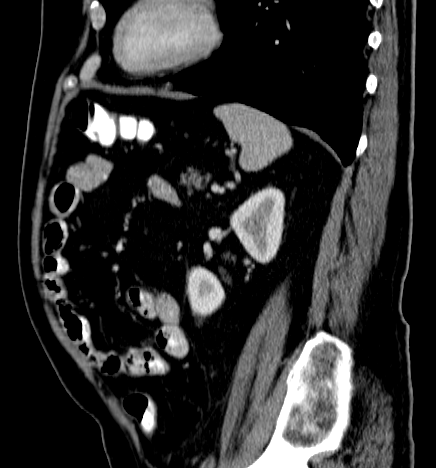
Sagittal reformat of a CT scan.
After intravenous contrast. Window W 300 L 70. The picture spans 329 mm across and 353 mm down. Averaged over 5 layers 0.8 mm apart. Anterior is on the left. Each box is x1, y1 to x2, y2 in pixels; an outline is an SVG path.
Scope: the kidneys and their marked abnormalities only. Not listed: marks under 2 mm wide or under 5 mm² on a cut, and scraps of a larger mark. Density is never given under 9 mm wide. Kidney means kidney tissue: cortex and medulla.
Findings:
Left kidney tissue: in two parts, outline M195 267H203L214 274L220 281L224 289L225 296L223 302L216 310L205 316L198 315L193 312L188 298V276L191 270Z and outline M269 186L278 188L284 195L285 202L283 230L281 242L276 255L269 262L259 263L253 259L245 250V248L231 227L230 222L233 213L251 195Z.
No focal abnormality is marked in the left kidney on this image.